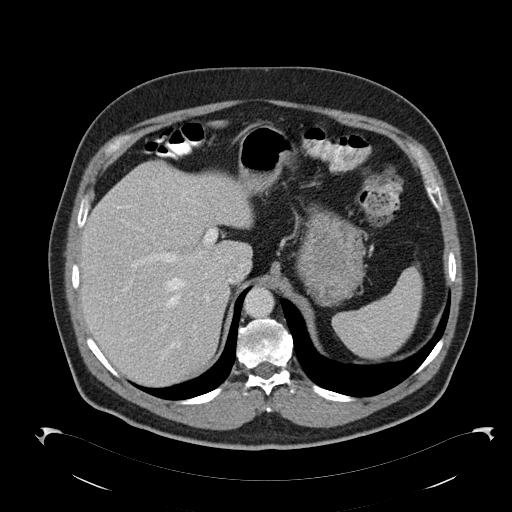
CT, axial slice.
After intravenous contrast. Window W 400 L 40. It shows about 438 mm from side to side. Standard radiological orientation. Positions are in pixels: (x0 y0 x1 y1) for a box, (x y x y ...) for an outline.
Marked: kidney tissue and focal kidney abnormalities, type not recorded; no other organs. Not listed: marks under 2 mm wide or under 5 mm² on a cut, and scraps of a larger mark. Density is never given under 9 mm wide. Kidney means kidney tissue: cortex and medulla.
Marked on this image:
The slice lies above the level of the kidneys, by less than 3 cm; no kidney tissue is cut.